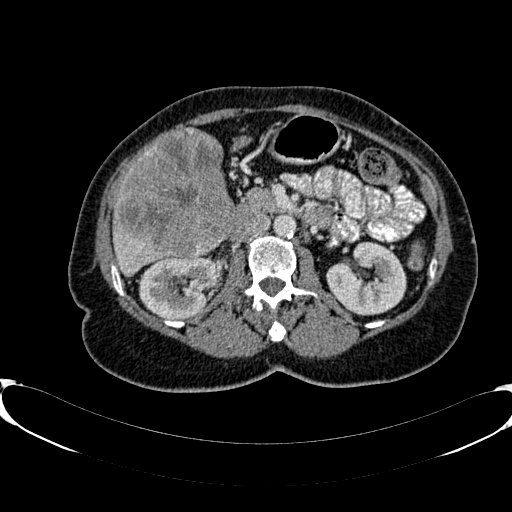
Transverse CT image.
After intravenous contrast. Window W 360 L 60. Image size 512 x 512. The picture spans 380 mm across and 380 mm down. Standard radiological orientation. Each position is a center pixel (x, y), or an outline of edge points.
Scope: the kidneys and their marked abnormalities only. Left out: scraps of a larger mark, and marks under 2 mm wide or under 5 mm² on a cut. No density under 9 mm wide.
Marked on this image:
Right kidney tissue: outline (195, 257) (203, 257) (204, 259) (212, 260) (214, 263) (217, 264) (218, 272) (217, 283) (213, 287) (208, 288) (206, 291) (203, 292) (203, 294) (206, 298) (206, 303) (201, 314) (197, 317) (187, 319) (167, 318) (156, 314) (142, 303) (140, 298) (140, 280) (143, 277) (144, 272) (148, 268) (162, 260) (194, 259). Left kidney tissue: outline (361, 243) (376, 243) (381, 245) (382, 247) (387, 248) (399, 259) (404, 271) (406, 272) (407, 287) (403, 299) (395, 307) (393, 307) (391, 310) (386, 311) (385, 313) (375, 315) (358, 315) (352, 313) (351, 311) (346, 309) (339, 300) (335, 298) (330, 290) (329, 284) (327, 283) (326, 276) (329, 269) (333, 265) (340, 263) (348, 264) (349, 267) (352, 269) (353, 273) (356, 275) (356, 277) (360, 279) (363, 283) (372, 284) (380, 281) (379, 276) (377, 275) (376, 269) (374, 267) (364, 267) (354, 259) (354, 249) (358, 244), cut through its middle third.
No focal abnormality is marked in either kidney on this image.